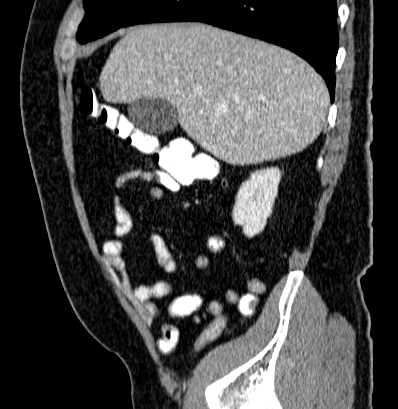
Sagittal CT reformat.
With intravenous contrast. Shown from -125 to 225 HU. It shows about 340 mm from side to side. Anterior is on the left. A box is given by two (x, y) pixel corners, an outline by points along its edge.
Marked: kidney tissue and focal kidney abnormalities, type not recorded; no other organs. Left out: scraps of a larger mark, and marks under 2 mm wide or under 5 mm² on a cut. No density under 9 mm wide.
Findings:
Right kidney tissue: outline (264, 168) (276, 168) (278, 170) (280, 175) (279, 186) (267, 222) (263, 228) (255, 235) (248, 235) (245, 231) (243, 231) (240, 228) (235, 219) (235, 204) (237, 202) (237, 193) (246, 179) (260, 172).
No focal abnormality is marked in the right kidney on this image.